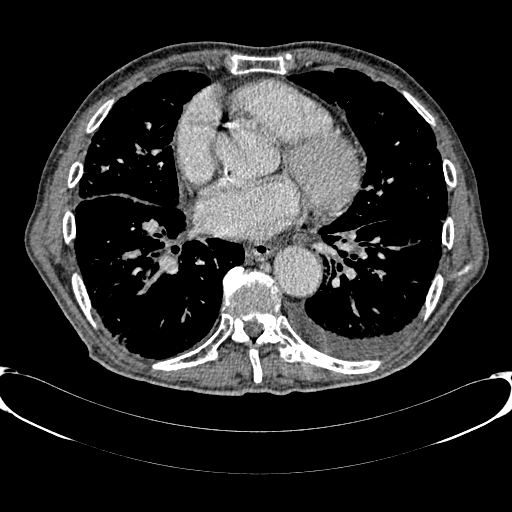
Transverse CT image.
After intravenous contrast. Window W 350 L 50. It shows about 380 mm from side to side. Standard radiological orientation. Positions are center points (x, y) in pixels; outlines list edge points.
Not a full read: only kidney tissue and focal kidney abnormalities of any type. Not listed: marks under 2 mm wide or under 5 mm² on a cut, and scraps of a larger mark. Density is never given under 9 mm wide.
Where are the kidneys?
This slice is roughly 9 cm above the level of the kidneys and shows no kidney.
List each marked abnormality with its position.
None.